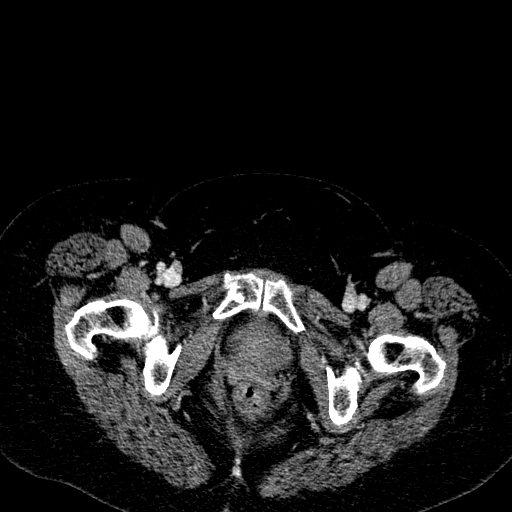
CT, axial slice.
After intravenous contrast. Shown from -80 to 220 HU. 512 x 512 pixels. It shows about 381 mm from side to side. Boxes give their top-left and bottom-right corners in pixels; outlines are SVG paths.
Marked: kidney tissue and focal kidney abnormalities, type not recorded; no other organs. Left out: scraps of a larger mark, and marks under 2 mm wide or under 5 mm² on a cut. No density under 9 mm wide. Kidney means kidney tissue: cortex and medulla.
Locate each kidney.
This slice is about 17 cm below the level of the kidneys and shows no kidney.
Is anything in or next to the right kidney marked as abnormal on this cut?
No.
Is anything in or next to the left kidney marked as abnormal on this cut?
No.